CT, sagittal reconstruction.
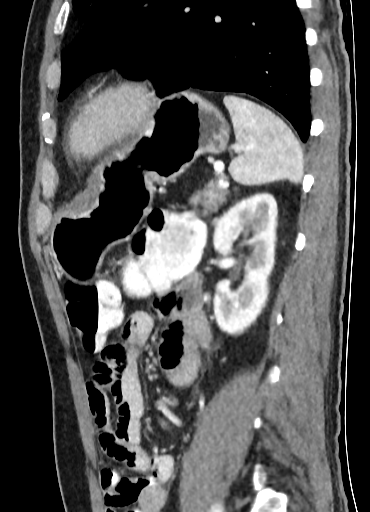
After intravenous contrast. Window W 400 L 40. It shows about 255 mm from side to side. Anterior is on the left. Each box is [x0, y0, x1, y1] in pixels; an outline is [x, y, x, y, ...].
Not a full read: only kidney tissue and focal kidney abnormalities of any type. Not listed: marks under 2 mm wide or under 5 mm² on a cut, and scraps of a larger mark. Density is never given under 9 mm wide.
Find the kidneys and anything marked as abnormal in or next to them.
Left kidney tissue: [211, 191, 279, 337].